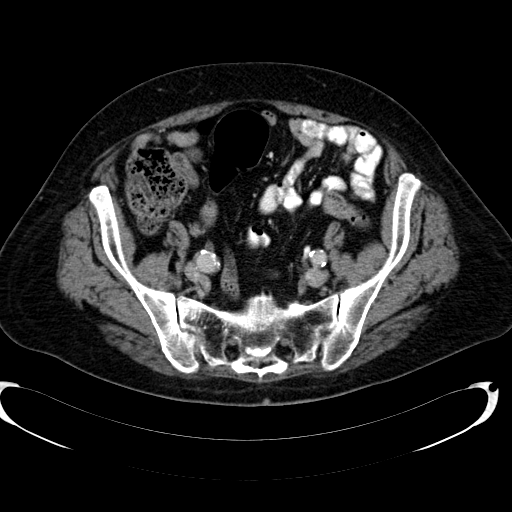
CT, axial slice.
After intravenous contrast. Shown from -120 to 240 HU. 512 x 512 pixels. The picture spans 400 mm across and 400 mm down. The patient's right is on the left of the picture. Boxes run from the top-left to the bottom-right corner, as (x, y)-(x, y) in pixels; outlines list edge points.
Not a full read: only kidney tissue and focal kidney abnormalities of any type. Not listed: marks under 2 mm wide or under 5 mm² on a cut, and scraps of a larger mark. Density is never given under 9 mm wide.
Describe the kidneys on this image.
No kidney is on this slice, which lies roughly 6 cm below the level of the kidneys.